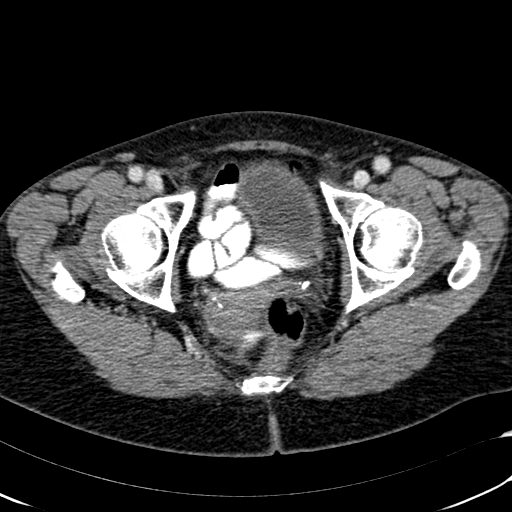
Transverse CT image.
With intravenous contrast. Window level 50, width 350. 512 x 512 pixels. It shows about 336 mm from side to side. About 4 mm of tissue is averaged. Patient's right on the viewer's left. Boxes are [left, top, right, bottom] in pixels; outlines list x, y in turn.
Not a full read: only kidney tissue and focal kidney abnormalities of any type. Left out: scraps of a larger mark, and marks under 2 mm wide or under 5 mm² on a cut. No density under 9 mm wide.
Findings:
This slice is about 15 cm below the level of the kidneys and shows no kidney.